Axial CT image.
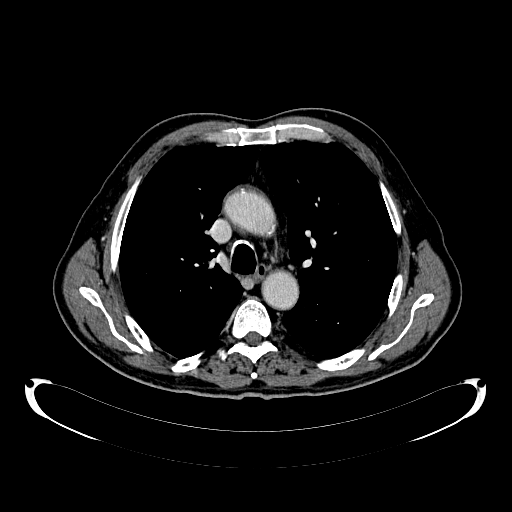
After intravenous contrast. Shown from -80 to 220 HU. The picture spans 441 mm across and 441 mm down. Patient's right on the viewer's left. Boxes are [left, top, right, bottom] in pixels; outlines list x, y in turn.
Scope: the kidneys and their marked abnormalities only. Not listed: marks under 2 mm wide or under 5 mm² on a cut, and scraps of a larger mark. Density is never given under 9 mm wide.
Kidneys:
This slice is roughly 17 cm above the level of the kidneys and shows no kidney.